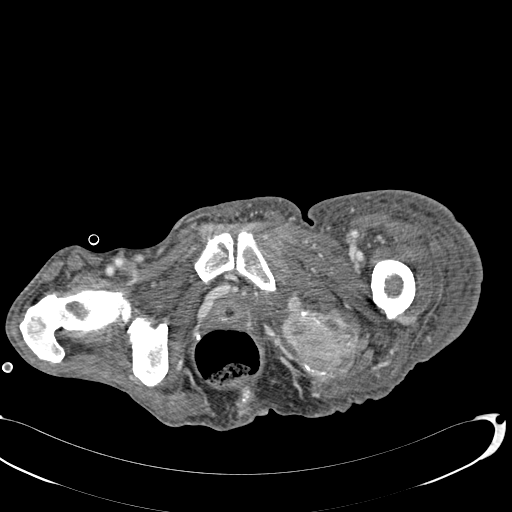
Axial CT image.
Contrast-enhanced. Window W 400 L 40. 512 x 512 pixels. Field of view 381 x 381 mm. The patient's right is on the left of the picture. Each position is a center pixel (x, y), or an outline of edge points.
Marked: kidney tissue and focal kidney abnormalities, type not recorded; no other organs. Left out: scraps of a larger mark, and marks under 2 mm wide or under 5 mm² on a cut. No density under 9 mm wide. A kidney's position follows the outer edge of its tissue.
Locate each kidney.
The slice lies below the level of the kidney, by about 15 cm; no kidney tissue is cut.
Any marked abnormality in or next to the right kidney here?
No.
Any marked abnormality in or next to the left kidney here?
No.